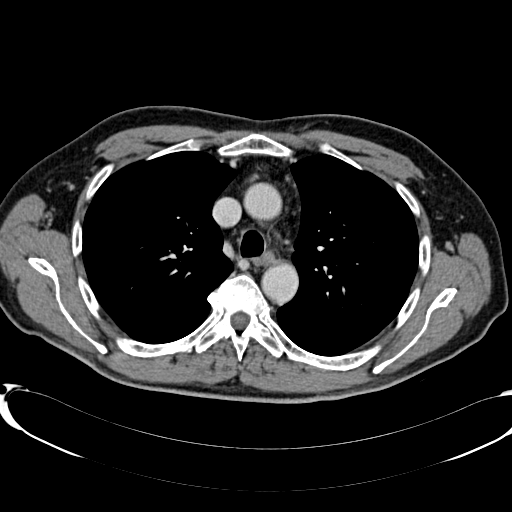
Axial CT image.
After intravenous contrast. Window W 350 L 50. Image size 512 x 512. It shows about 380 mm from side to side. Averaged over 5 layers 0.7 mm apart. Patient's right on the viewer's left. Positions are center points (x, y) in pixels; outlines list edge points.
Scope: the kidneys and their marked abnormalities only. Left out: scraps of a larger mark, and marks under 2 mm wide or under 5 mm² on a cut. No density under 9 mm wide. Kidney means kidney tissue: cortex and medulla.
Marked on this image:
No kidney is on this slice, which lies roughly 23 cm above the level of the kidney.